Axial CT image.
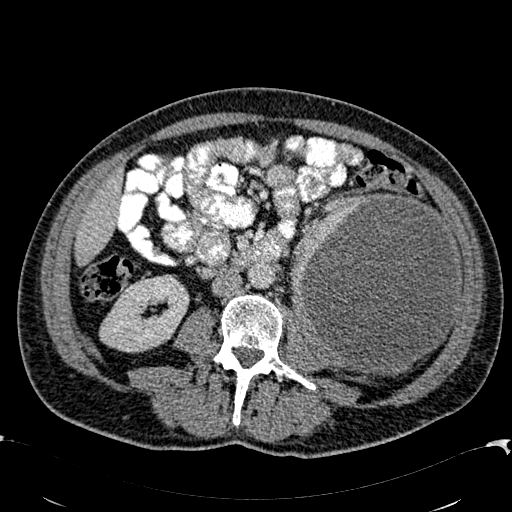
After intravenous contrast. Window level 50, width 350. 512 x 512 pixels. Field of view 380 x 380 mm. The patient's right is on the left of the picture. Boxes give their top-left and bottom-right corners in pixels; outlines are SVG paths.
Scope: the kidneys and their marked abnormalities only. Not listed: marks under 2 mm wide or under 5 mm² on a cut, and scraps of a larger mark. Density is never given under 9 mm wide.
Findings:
Right kidney x1=97 y1=274 x2=192 y2=353. Left kidney tissue: outline M369 193L374 194L359 202L324 237L309 257L306 265L305 275L303 278L302 289L305 310L317 335L338 361L349 367L363 371L360 373L350 370H344L333 366L320 358L313 351L304 336L300 325L297 309L294 304L291 292V272L294 267L295 255L298 248L307 230L322 209L332 202L349 199Z.
The left kidney has an abnormality of 134 by 119 mm, outline M375 194L400 195L412 198L441 218L451 232L461 262L460 300L447 336L437 350L424 357L413 366L397 373L387 375L366 373L348 367L337 361L324 346L314 331L305 311L302 294L303 277L305 274L306 264L309 256L324 236L358 202Z; about 15 HU inside, darker than the nearby kidney tissue (about 75 HU).
No focal abnormality is marked in the right kidney on this image.